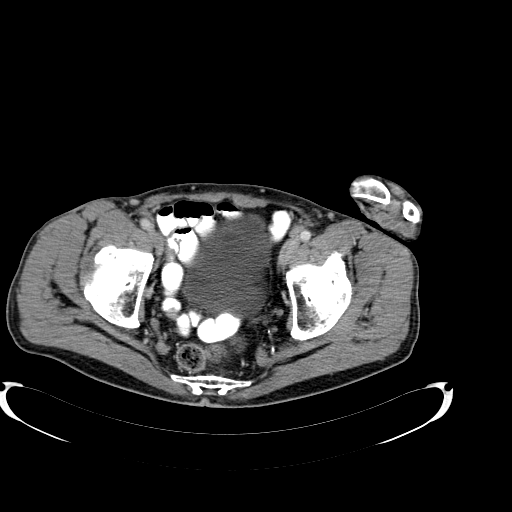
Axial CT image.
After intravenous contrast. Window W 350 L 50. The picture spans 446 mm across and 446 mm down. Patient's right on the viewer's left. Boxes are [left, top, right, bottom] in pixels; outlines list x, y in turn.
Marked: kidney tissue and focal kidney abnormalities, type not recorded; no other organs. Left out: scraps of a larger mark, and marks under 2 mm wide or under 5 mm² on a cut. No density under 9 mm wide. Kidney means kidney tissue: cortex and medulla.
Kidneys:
This slice is about 14 cm below the level of the kidneys and shows no kidney.